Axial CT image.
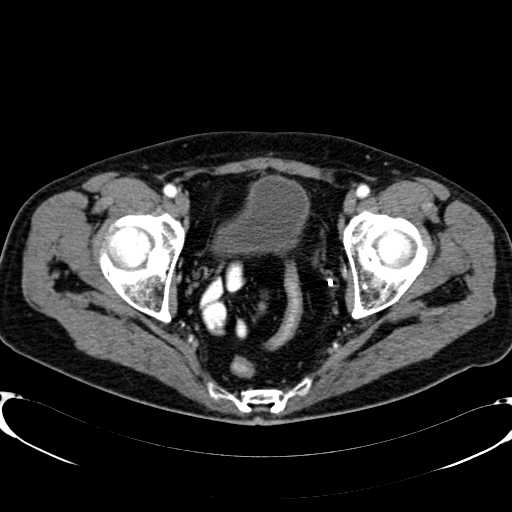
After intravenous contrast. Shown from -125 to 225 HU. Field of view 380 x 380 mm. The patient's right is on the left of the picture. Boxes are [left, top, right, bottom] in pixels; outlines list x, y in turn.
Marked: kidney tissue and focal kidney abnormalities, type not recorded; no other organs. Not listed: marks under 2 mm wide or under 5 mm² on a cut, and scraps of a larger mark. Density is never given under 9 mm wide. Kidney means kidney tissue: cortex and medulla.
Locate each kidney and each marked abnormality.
This slice is about 17 cm below the level of the kidneys and shows no kidney.